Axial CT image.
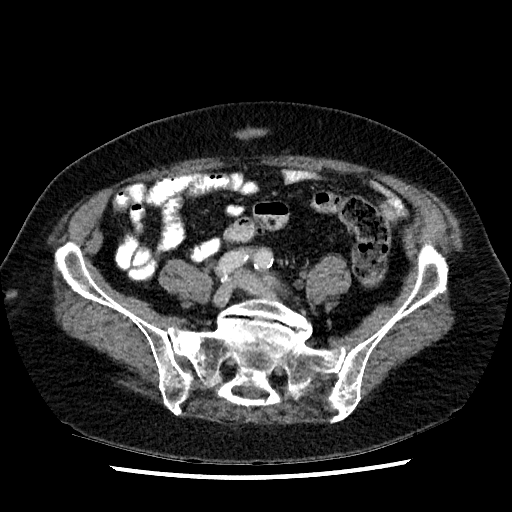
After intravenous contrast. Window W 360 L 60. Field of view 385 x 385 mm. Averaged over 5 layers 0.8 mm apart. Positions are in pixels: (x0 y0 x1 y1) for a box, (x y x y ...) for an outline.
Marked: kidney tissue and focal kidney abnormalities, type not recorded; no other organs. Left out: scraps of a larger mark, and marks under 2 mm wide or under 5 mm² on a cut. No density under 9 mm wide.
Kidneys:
The slice lies below the level of the kidneys, by about 7 cm; no kidney tissue is cut.